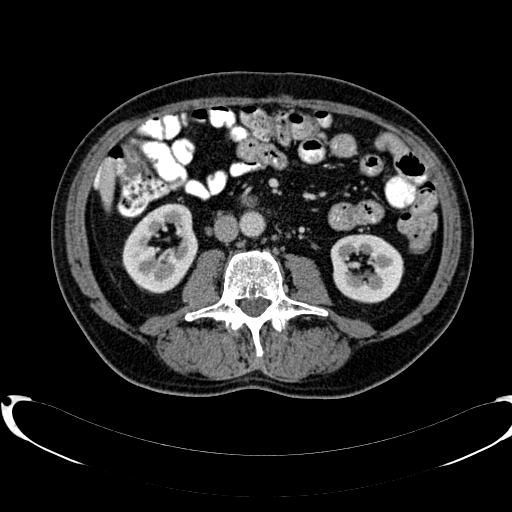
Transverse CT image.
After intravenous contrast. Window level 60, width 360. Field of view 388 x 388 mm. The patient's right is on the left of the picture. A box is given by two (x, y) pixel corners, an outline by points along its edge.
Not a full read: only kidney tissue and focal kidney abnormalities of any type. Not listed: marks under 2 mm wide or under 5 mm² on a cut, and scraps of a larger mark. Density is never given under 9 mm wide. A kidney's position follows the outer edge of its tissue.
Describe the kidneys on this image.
Right kidney tissue: (121, 202)-(199, 295). The left renal parenchyma is at (329, 233)-(406, 304).
No focal abnormality is recorded in either kidney on this cut.